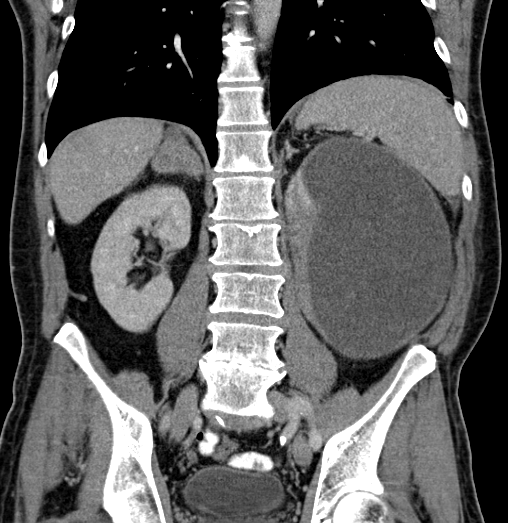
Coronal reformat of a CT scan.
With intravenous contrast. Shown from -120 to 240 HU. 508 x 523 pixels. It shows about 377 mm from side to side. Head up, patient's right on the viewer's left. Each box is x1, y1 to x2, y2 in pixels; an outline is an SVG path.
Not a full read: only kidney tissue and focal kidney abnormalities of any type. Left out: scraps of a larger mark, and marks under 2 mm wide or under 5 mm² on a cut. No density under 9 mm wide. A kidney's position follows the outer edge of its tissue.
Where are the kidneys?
Right kidney x1=88 y1=184 x2=194 y2=333. Left kidney tissue: outline M300 170L303 186L314 204L316 218L315 238L308 248L306 257L310 276V304L308 308L312 315V318L309 319L306 317L298 298L293 271L292 254L286 238L285 226L284 205L286 197L293 179Z.
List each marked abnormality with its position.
- The left kidney has a focal abnormality of 166 x 115 mm, outline M335 138L367 139L381 146L386 153L396 156L403 160L424 180L428 186L439 207L450 237V260L452 272L448 290L437 316L422 333L416 336L412 342L390 355L379 358H364L352 355H343L336 352L329 346L317 331L315 326L310 322V318L312 317L308 309L310 303V277L306 256L308 247L315 237L316 220L313 203L305 191L301 181V168L306 159L315 150L319 143Z; average density 10 HU, close to water in density, hypodense to the adjacent parenchyma (60 HU).
No focal abnormality is marked in the right kidney on this image.